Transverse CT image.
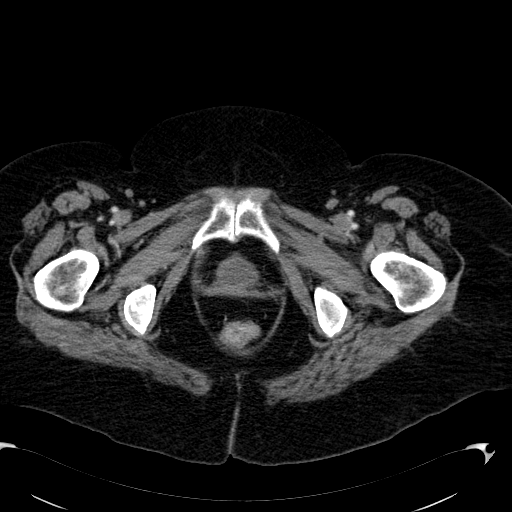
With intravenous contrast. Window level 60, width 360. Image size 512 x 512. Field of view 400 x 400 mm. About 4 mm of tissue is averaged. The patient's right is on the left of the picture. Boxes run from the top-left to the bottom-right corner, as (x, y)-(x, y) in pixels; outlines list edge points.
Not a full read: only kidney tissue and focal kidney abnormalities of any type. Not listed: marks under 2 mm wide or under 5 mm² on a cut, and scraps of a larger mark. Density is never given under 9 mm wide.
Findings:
No kidney is on this slice, which lies about 21 cm below the level of the kidneys.